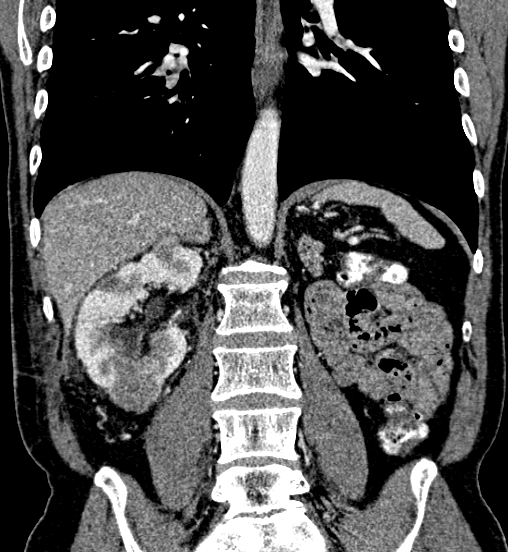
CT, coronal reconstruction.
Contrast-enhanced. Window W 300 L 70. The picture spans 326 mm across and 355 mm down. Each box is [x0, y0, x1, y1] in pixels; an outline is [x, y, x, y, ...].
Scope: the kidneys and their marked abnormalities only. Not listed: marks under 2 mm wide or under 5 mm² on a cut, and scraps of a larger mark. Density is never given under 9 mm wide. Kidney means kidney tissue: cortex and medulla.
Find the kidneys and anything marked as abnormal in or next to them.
Right kidney tissue: in two parts, outline [168, 239, 176, 239, 182, 241, 189, 249, 195, 251, 197, 256, 202, 259, 203, 265, 200, 270, 199, 276, 195, 284, 189, 288, 177, 287, 168, 284, 165, 281, 154, 281, 151, 284, 147, 295, 136, 299, 126, 309, 111, 317, 106, 322, 106, 325, 108, 327, 106, 335, 114, 344, 117, 341, 118, 354, 106, 360, 100, 365, 101, 373, 104, 375, 107, 373, 107, 370, 109, 368, 113, 367, 115, 369, 116, 378, 113, 382, 112, 387, 103, 388, 95, 383, 90, 371, 78, 357, 76, 352, 76, 329, 79, 311, 90, 293, 94, 291, 109, 276, 115, 274, 119, 269, 128, 263, 138, 262, 144, 256, 157, 249, 158, 250, 156, 256, 159, 259, 169, 260, 171, 258, 171, 256, 166, 252, 166, 249, 169, 247, 164, 242] and outline [170, 319, 178, 319, 179, 320, 179, 328, 185, 334, 187, 352, 174, 373, 163, 383, 159, 381, 153, 380, 155, 377, 159, 377, 163, 374, 169, 363, 169, 360, 172, 357, 172, 353, 175, 351, 173, 347, 174, 342, 165, 337, 160, 332]. The left kidney is absent.
[{"finding": "abnormality", "kidney": "right", "size": "55 x 42 mm", "density": "attenuation near 70 HU, hypodense to the adjacent parenchyma (155 HU)", "location": "outline [156, 331, 163, 333, 168, 338, 175, 341, 173, 346, 175, 352, 172, 354, 172, 358, 163, 375, 161, 377, 156, 377, 154, 379, 155, 381, 161, 382, 161, 390, 159, 392, 159, 395, 152, 402, 145, 413, 137, 415, 135, 411, 129, 411, 120, 408, 111, 400, 110, 395, 106, 388, 110, 387, 113, 384, 113, 381, 115, 379, 115, 371, 112, 367, 107, 371, 107, 375, 102, 375, 99, 365, 103, 361, 117, 354, 124, 355, 127, 358, 137, 359, 140, 359, 147, 356, 152, 349, 148, 343, 149, 335]"},
{"finding": "abnormality", "kidney": "right", "site": "upper third", "size": "14 x 11 mm", "density": "about 60 HU inside, lower than the kidney tissue beside it (about 130 HU)", "location": "[153, 242, 173, 262]"}]